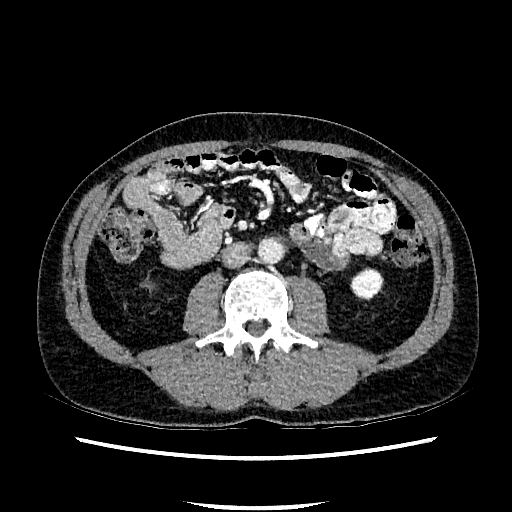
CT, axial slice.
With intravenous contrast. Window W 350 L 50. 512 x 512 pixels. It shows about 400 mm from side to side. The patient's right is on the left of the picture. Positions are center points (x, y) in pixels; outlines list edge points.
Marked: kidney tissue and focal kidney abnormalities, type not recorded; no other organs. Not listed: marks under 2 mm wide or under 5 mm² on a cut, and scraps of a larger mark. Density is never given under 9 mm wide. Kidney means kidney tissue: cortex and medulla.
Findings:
Right kidney tissue: center (152, 287). Left kidney tissue: outline (366, 269) (378, 271) (381, 275) (381, 278) (383, 279) (383, 285) (381, 286) (379, 292) (371, 298) (358, 297) (353, 292) (352, 289) (353, 278) (357, 274) (359, 274) (361, 271); the slice crosses its lower third.
No focal abnormality is recorded in either kidney on this cut.